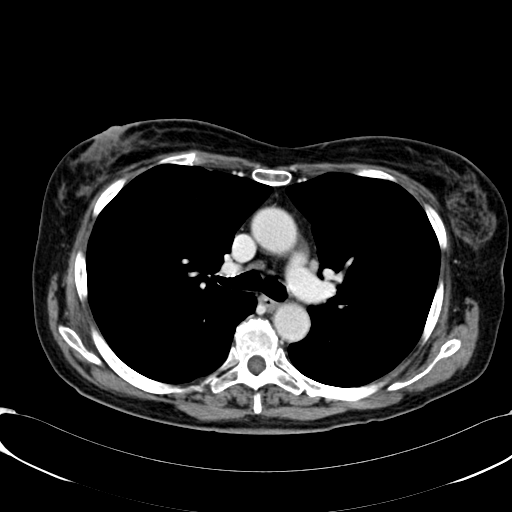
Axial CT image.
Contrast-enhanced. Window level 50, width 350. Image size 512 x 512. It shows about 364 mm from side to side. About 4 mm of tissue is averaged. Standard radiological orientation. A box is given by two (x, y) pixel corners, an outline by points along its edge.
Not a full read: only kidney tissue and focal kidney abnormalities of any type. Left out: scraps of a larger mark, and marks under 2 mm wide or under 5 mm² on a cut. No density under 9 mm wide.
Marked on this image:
The slice lies above the level of the kidneys, by roughly 18 cm; no kidney tissue is cut.